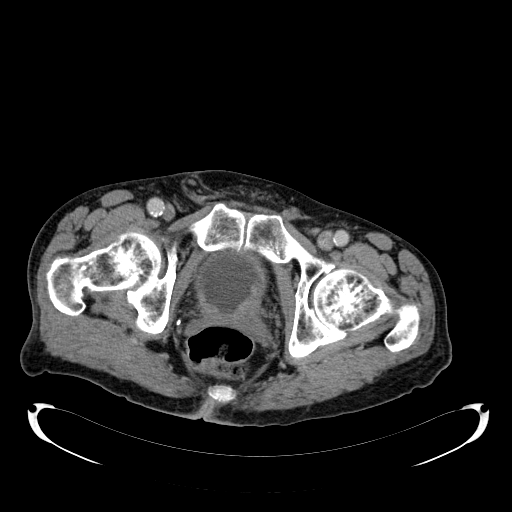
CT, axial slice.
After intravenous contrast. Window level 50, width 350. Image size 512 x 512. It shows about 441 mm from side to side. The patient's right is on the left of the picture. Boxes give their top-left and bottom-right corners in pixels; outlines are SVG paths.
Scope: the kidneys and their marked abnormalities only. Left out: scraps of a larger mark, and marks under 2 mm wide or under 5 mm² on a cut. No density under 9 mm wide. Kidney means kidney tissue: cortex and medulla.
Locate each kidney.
The slice lies below the level of the kidneys, by roughly 14 cm; no kidney tissue is cut.
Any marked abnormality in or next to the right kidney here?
No.
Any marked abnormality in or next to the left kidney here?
No.